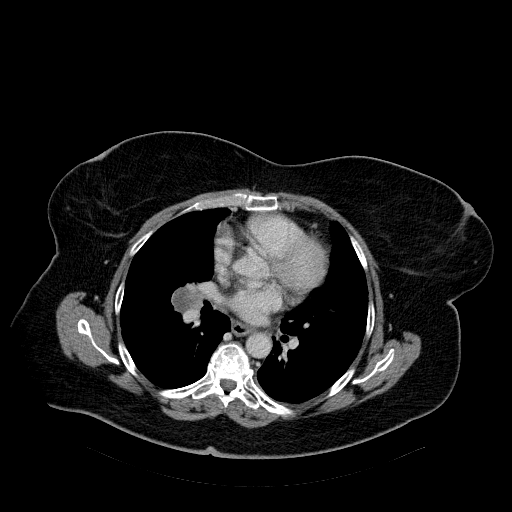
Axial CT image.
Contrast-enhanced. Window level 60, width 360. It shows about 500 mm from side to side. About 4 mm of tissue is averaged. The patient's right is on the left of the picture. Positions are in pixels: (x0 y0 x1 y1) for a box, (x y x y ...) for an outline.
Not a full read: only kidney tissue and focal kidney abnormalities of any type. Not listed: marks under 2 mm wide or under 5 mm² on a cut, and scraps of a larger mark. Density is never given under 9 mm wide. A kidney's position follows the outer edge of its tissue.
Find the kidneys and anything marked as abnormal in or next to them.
This slice is roughly 13 cm above the level of the kidneys and shows no kidney.